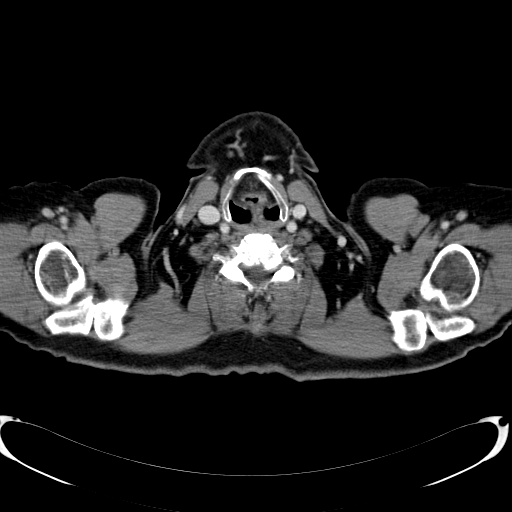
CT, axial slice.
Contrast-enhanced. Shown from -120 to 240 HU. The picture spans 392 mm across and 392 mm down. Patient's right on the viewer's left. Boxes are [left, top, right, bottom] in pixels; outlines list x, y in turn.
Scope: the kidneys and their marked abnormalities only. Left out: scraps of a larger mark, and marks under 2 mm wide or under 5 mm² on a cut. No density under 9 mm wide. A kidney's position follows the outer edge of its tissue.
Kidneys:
The slice lies above the level of the kidneys, by about 30 cm; no kidney tissue is cut.